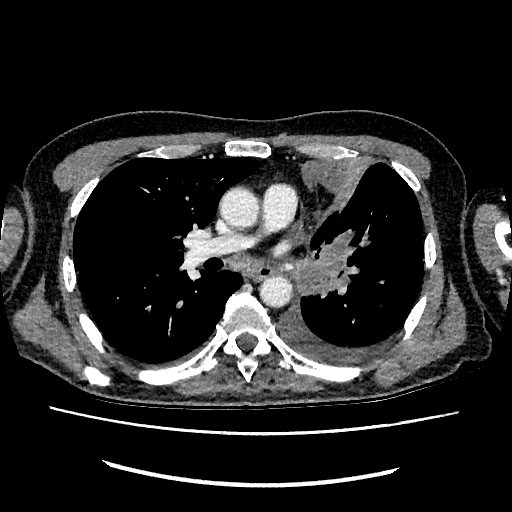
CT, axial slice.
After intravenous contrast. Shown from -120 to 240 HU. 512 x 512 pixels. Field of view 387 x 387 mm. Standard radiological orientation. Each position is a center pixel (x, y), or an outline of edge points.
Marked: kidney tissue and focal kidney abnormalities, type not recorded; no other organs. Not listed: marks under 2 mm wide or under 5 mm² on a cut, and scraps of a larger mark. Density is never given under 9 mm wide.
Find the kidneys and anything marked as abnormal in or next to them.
This slice is roughly 16 cm above the level of the kidney and shows no kidney.